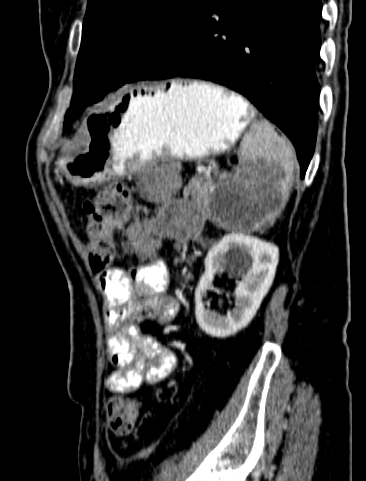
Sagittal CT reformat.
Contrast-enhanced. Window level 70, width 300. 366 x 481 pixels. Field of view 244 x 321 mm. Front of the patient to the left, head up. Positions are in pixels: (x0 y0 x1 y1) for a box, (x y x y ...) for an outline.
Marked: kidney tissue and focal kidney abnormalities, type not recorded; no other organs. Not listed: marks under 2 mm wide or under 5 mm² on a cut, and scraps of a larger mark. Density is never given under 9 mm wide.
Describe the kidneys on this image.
Left kidney tissue: outline (230 233 245 233 249 236 265 240 273 245 279 251 279 261 271 288 265 296 264 300 260 304 256 312 256 315 252 318 245 328 240 329 240 332 237 332 223 339 218 339 216 337 207 335 202 332 197 324 197 320 195 317 195 290 205 273 204 260 207 252 222 238).
| Finding | Site and notes | Size | Density | Location |
|---|---|---|---|---|
| focal lesion, left kidney | - | 22 x 20 mm | average density 20 HU, close to water in density, hypodense to the adjacent parenchyma (130 HU) | (223 246 254 279) |